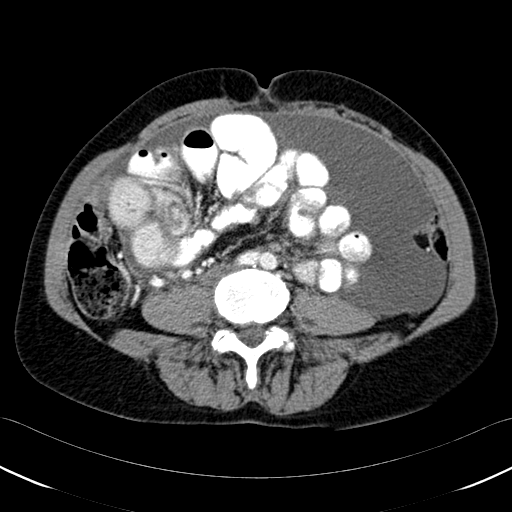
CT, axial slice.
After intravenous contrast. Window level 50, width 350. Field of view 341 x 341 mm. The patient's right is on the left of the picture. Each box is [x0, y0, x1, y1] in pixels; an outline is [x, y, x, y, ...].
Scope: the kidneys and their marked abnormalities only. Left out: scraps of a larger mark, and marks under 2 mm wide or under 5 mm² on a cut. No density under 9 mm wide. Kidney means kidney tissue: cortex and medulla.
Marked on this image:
No kidney is on this slice, which lies roughly 3 cm below the level of the kidneys.